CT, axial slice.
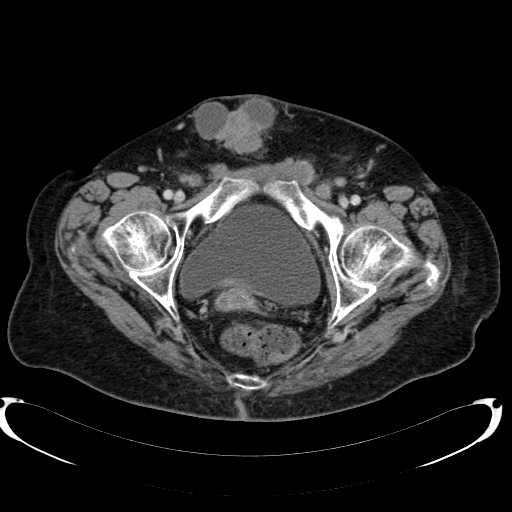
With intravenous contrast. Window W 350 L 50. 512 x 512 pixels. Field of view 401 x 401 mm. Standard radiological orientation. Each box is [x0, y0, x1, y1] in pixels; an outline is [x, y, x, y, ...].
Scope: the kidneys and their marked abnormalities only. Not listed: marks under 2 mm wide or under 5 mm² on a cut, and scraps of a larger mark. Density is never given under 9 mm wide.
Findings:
The slice lies below the level of the kidneys, by about 14 cm; no kidney tissue is cut.